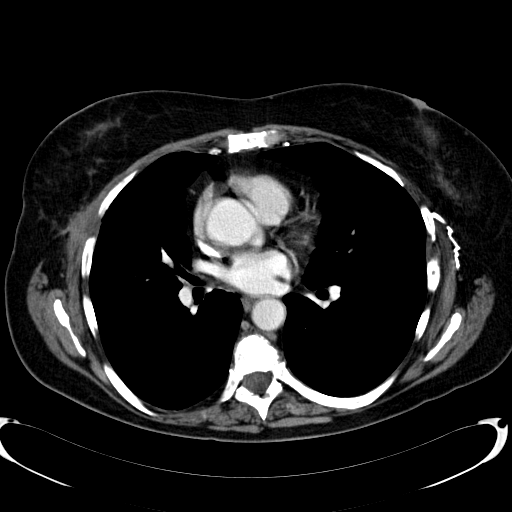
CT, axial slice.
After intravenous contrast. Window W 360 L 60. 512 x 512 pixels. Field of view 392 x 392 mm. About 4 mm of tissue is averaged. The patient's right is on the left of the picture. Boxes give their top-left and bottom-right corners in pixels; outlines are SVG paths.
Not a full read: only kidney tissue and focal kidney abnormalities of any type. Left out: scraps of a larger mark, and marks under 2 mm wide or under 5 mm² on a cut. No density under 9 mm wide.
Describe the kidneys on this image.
This slice is about 15 cm above the level of the kidneys and shows no kidney.